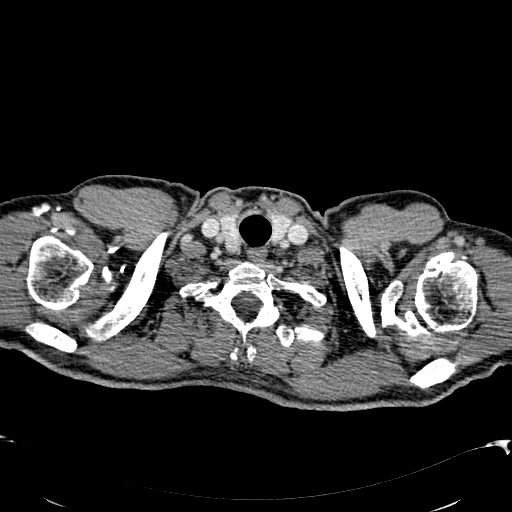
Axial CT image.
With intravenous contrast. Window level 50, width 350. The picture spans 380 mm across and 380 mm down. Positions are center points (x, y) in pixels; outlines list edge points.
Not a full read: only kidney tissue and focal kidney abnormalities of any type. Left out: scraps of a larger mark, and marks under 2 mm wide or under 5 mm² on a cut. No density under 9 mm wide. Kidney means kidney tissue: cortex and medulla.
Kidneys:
No kidney is on this slice, which lies roughly 26 cm above the level of the kidneys.